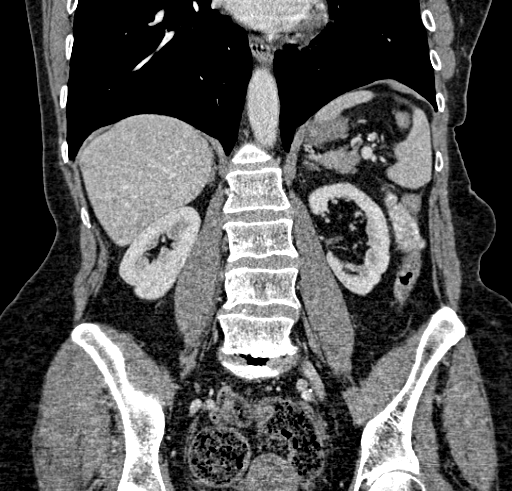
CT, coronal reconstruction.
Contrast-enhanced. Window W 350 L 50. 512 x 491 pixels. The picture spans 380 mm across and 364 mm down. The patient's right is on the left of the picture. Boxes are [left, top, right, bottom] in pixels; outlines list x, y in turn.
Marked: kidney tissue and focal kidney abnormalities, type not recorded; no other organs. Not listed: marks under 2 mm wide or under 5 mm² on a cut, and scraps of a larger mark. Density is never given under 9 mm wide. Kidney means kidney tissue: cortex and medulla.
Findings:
The right renal parenchyma is at [118, 204, 201, 302]. The left renal parenchyma is at [308, 182, 392, 296].
No focal abnormality is marked in either kidney on this image.